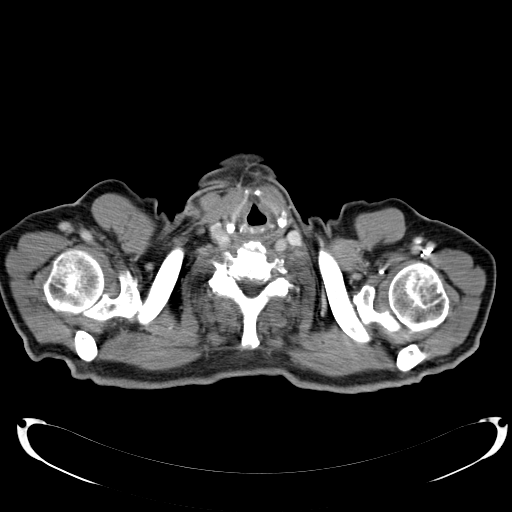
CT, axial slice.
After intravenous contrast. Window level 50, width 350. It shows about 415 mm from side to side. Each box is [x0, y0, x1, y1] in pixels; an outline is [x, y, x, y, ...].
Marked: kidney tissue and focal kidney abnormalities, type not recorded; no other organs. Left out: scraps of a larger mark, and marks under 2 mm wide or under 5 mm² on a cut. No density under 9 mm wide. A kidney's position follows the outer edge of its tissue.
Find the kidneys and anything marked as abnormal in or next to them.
No kidney is on this slice, which lies roughly 33 cm above the level of the kidneys.